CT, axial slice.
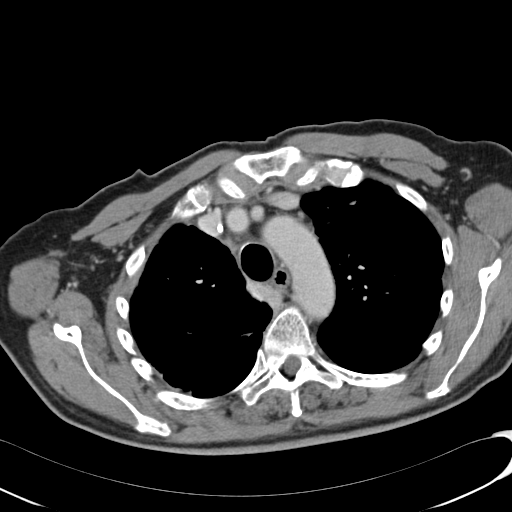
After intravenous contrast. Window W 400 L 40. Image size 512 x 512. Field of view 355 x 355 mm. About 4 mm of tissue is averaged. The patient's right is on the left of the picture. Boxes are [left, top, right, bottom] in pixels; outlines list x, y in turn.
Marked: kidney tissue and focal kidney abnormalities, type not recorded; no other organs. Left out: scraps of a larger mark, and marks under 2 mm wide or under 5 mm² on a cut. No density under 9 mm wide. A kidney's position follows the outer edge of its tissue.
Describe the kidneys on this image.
This slice is about 20 cm above the level of the kidneys and shows no kidney.